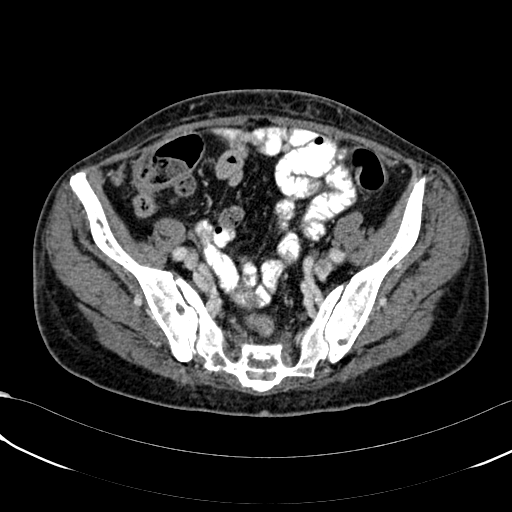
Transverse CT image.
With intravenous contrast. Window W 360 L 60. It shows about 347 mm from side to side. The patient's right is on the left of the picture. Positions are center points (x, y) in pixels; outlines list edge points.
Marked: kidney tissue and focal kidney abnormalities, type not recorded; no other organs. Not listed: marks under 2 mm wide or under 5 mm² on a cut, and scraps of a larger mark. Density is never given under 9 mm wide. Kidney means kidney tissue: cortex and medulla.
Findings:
This slice is about 7 cm below the level of the kidneys and shows no kidney.